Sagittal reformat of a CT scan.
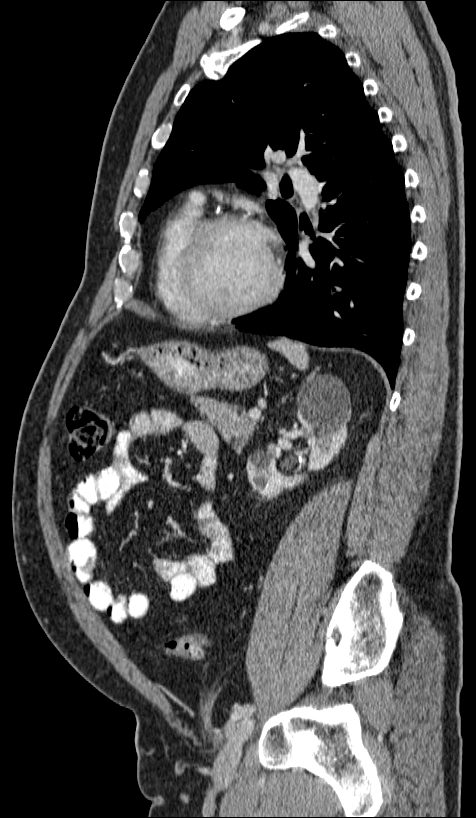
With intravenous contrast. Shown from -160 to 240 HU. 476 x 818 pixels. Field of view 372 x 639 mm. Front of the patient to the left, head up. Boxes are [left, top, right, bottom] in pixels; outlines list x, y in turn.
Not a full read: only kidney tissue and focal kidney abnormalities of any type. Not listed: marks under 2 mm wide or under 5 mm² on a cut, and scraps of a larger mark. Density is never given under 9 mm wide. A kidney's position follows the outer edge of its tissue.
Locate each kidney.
Left kidney tissue: in two parts, outline [247, 462, 256, 468, 268, 468, 271, 465, 271, 463, 274, 463, 279, 474, 299, 474, 303, 477, 298, 486, 283, 488, 282, 491, 274, 497, 264, 497, 259, 492, 257, 492, 252, 488, 248, 478] and outline [298, 411, 310, 424, 318, 428, 321, 428, 325, 434, 331, 434, 335, 430, 338, 430, 342, 424, 348, 421, 347, 436, 342, 447, 335, 457, 327, 465, 321, 468, 312, 468, 310, 465, 310, 449, 307, 444, 305, 431].
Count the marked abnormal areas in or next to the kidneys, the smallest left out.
Three.
The left kidney has a lesion of 18 by 15 mm, anterior part, outline [256, 451, 267, 451, 269, 453, 270, 456, 272, 457, 272, 463, 269, 468, 255, 468, 249, 463, 250, 459, 249, 456]; average density 10 HU, darker than the nearby kidney tissue (about 105 HU).
The left kidney has a lesion of 12 by 11 mm, anterior lower pole, at [252, 475, 269, 491]; average density 15 HU, close to water in density.
The left kidney has a lesion of 48 by 41 mm, upper pole, outline [316, 374, 333, 374, 343, 382, 349, 392, 349, 418, 341, 427, 340, 430, 337, 430, 332, 434, 324, 434, 319, 428, 311, 426, 302, 417, 299, 411, 298, 396, 300, 386]; mean about 5 HU, lower than the kidney tissue beside it (about 80 HU).